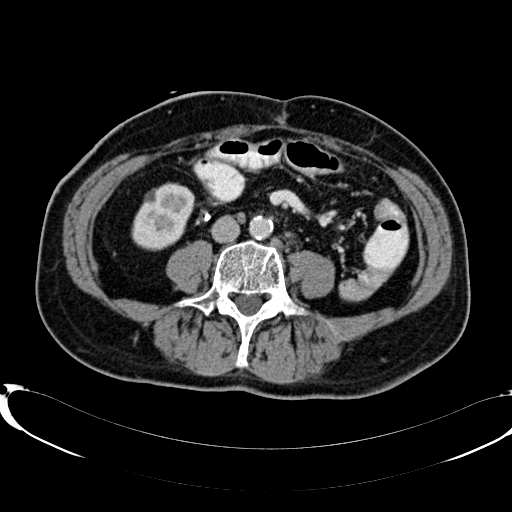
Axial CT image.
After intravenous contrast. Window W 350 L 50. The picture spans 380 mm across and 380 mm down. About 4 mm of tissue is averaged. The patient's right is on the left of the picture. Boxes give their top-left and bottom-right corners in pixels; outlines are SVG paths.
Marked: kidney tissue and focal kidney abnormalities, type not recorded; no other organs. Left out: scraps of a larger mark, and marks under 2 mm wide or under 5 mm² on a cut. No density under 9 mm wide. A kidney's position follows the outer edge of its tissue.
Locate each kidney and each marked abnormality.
Right kidney tissue: outline M167 183H177L178 185L186 187L194 195L193 210L191 211L189 218L187 219L185 230L183 231L182 236L179 238L178 241L162 249H147L140 247L134 241L133 238V224L137 213L139 212L141 206L143 205V202H155L156 188L166 185Z, at the level of its lower pole. No left kidney on this image.
The right kidney has a lesion of 12 mm, anterolateral part, at x1=142 y1=187 x2=157 y2=203; mean about 5 HU, near water density.